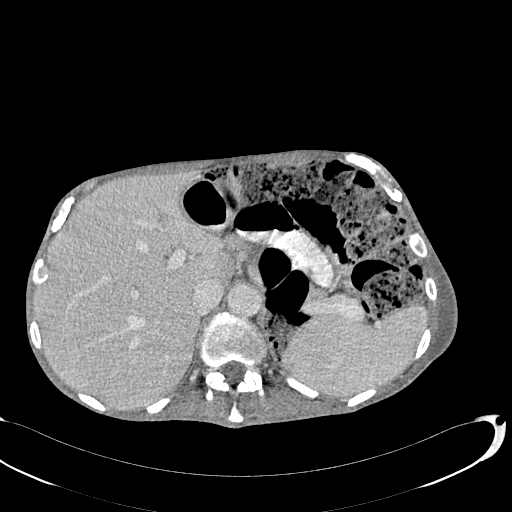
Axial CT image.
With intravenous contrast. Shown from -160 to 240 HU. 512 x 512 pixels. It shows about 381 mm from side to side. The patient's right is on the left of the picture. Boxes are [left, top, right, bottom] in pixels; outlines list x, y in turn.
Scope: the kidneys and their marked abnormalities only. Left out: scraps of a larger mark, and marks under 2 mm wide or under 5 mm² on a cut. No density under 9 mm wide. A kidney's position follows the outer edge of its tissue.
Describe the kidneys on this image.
The slice lies above the level of the kidney, by about 4 cm; no kidney tissue is cut.